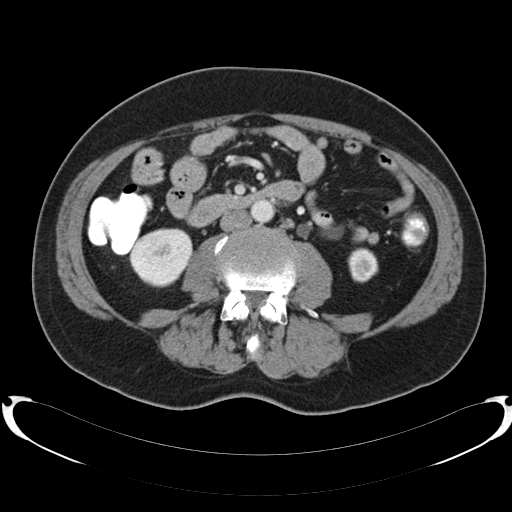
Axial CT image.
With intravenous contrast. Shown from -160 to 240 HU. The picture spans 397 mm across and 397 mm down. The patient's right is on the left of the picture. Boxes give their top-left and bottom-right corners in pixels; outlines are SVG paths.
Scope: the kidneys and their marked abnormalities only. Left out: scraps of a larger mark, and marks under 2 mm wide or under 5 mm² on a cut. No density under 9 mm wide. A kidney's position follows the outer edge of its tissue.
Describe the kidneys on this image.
Right kidney tissue: x1=128 y1=227 x2=194 y2=287, cut through its lower pole. Left kidney tissue: x1=346 y1=247 x2=380 y2=284, cut through its lower pole.
No focal abnormality is marked in either kidney on this image.